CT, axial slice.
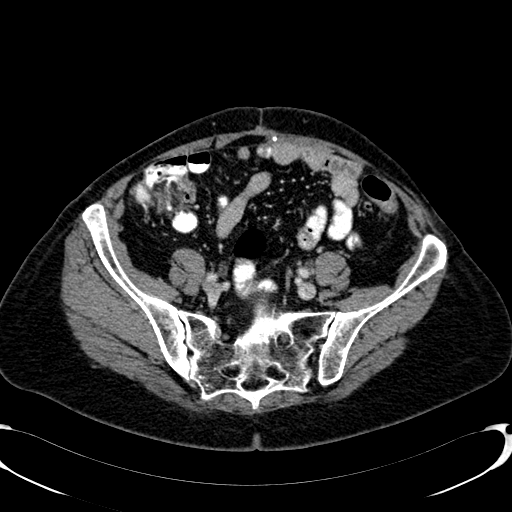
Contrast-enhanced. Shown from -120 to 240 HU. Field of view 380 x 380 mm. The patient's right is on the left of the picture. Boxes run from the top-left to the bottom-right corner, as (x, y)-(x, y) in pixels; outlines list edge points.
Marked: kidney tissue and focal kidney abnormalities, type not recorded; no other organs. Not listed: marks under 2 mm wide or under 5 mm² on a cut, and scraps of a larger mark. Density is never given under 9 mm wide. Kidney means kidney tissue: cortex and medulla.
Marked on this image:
This slice is about 7 cm below the level of the kidneys and shows no kidney.